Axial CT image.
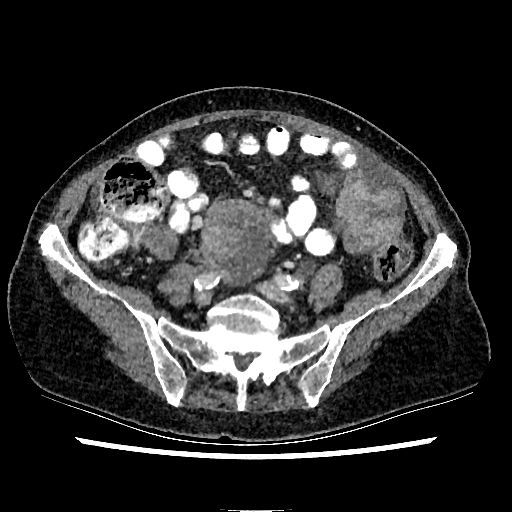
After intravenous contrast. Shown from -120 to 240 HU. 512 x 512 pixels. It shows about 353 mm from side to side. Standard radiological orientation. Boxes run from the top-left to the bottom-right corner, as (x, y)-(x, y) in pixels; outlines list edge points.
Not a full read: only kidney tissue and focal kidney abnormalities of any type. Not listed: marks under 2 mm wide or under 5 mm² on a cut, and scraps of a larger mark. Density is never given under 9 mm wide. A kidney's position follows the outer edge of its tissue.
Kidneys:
This slice is roughly 5 cm below the level of the kidneys and shows no kidney.